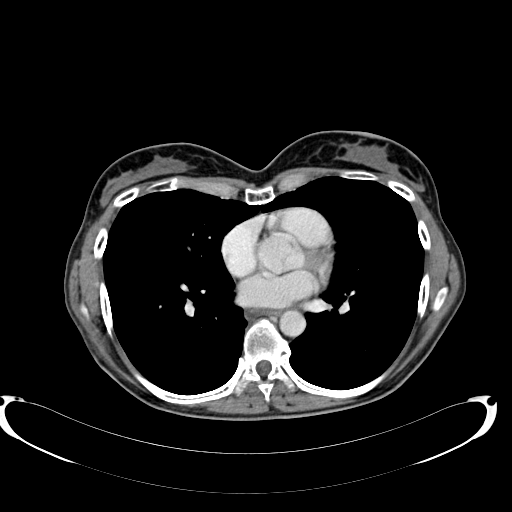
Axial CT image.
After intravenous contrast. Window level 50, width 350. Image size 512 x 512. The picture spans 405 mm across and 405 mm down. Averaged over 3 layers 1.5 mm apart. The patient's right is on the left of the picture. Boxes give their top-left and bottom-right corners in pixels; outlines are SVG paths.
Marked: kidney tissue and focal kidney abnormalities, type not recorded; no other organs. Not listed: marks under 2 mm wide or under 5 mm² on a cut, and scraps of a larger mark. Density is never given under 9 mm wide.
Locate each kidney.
This slice is roughly 12 cm above the level of the kidney and shows no kidney.
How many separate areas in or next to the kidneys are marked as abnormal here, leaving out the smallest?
None.